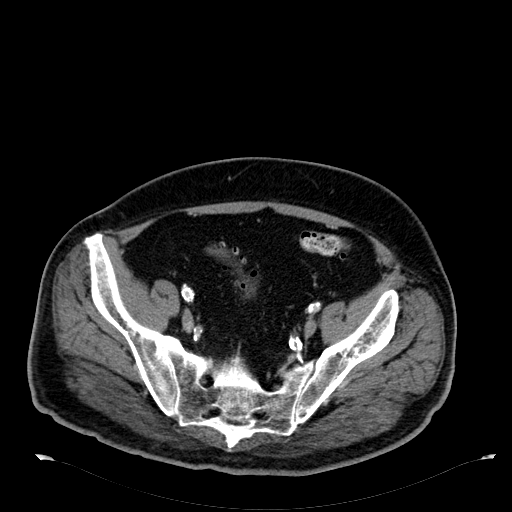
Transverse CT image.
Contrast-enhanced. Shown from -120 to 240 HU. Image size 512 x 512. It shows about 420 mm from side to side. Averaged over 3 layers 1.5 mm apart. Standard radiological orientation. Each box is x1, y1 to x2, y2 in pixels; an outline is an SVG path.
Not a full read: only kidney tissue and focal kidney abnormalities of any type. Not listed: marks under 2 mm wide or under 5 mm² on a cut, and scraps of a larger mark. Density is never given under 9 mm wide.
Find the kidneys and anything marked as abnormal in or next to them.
No kidney is on this slice, which lies roughly 12 cm below the level of the kidneys.